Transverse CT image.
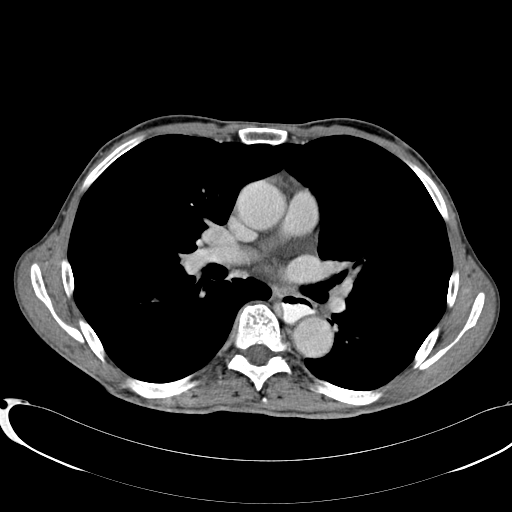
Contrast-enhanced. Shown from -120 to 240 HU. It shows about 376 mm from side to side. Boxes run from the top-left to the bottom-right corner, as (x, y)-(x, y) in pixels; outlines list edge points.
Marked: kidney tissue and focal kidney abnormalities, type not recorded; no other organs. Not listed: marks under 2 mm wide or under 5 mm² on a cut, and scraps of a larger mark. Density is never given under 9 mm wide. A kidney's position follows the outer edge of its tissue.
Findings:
No kidney is on this slice, which lies roughly 12 cm above the level of the kidneys.